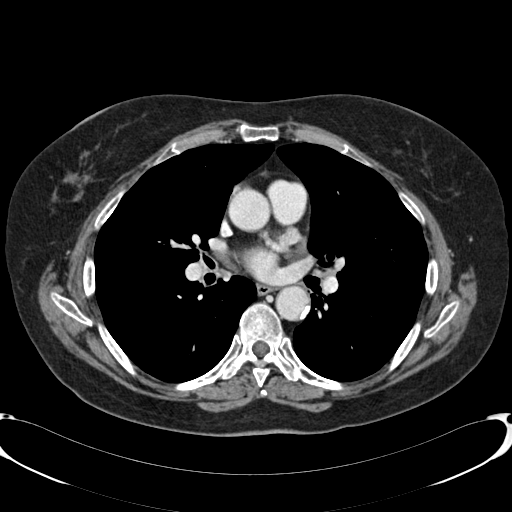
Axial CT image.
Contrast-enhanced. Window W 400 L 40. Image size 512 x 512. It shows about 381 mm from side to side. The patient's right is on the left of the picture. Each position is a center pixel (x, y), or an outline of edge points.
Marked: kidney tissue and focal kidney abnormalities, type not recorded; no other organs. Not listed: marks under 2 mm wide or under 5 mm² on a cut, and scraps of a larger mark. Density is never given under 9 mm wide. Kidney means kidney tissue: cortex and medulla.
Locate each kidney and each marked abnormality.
No kidney is on this slice, which lies roughly 13 cm above the level of the kidney.